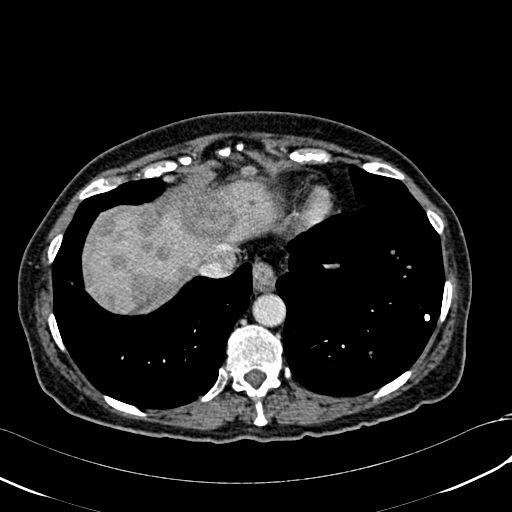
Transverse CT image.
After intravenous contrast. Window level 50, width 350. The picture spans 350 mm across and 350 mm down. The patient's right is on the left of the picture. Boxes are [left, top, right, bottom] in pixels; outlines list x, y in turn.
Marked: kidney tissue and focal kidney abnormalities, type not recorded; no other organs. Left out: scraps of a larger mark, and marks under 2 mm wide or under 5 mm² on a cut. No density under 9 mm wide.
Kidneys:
The slice lies above the level of the kidneys, by about 6 cm; no kidney tissue is cut.